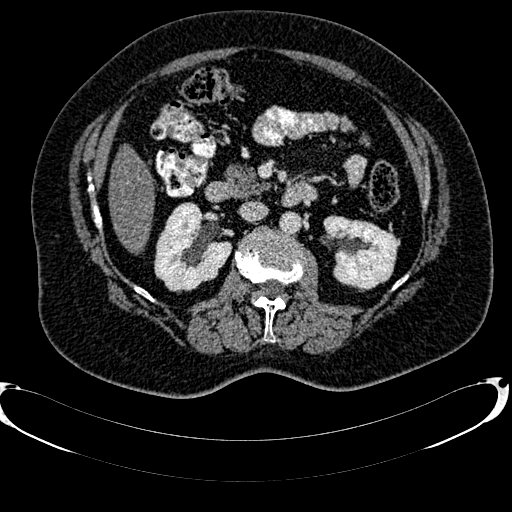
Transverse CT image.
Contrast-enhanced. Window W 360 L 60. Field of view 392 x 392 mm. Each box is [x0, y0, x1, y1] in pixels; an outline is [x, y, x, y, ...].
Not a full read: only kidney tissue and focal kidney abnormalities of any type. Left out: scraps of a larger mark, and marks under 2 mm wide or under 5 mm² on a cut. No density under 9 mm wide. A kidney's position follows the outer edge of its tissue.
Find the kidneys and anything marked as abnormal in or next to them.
Right kidney tissue: outline [183, 204, 194, 204, 199, 208, 200, 211, 199, 226, 191, 241, 190, 247, 187, 248, 184, 252, 184, 262, 189, 267, 195, 266, 200, 261, 208, 246, 212, 245, 213, 243, 230, 242, 232, 245, 232, 251, 227, 260, 218, 270, 216, 277, 193, 290, 169, 291, 172, 289, 167, 287, 167, 284, 158, 277, 156, 272, 157, 247, 160, 237, 164, 231, 169, 218, 175, 209], at the level of its interpolar region. Left kidney tissue: outline [329, 216, 340, 216, 350, 221, 368, 222, 377, 227, 380, 227, 378, 229, 387, 234, 395, 236, 397, 241, 396, 262, 392, 274, 384, 282, 373, 288, 357, 288, 345, 284, 338, 279, 334, 272, 337, 252, 344, 251, 351, 254, 355, 254, 365, 249, 367, 244, 360, 237, 343, 237, 339, 234, 329, 234, 327, 231, 326, 223, 325, 223, 324, 226, 324, 220].
No focal abnormality is marked in either kidney on this image.